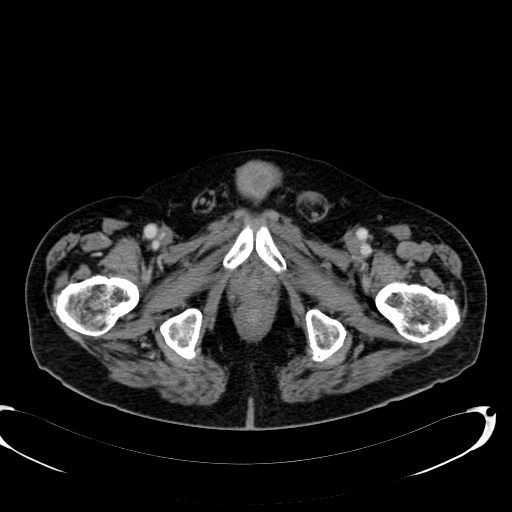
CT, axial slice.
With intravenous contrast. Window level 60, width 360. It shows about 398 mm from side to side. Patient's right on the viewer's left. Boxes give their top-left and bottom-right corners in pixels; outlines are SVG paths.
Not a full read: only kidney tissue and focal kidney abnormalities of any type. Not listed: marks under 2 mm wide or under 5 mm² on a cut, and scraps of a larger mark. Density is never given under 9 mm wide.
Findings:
No kidney is on this slice, which lies roughly 23 cm below the level of the kidneys.